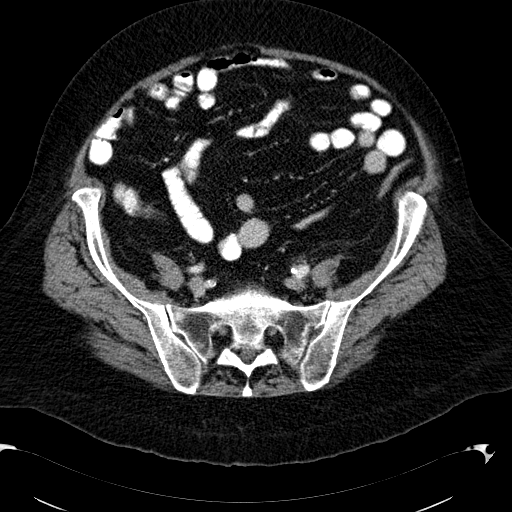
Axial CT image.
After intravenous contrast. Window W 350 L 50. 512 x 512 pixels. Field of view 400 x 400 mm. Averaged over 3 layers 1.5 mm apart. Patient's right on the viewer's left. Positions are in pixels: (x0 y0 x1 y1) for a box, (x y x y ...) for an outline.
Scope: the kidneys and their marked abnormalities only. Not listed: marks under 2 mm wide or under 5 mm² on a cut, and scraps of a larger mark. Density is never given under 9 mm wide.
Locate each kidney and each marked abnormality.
The slice lies below the level of the kidneys, by roughly 7 cm; no kidney tissue is cut.